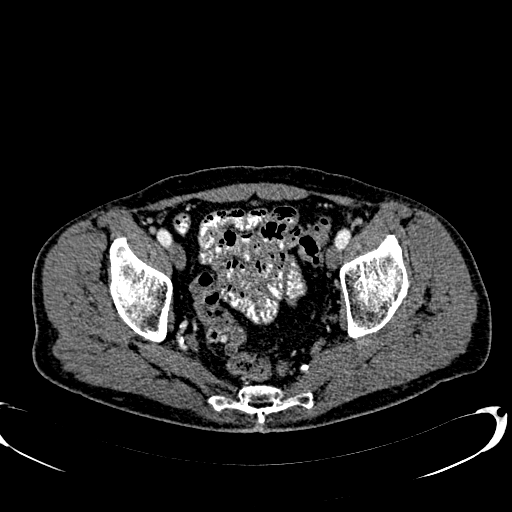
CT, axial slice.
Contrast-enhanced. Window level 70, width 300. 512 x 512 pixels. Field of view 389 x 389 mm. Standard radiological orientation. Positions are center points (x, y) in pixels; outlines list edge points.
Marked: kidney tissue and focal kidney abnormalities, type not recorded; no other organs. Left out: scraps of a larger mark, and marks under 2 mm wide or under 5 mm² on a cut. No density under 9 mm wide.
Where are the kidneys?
No kidney is on this slice, which lies about 14 cm below the level of the kidney.
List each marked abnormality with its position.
None.